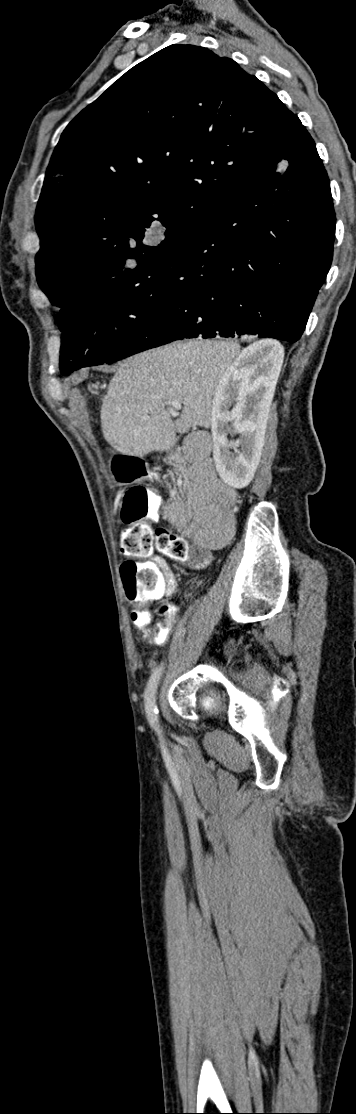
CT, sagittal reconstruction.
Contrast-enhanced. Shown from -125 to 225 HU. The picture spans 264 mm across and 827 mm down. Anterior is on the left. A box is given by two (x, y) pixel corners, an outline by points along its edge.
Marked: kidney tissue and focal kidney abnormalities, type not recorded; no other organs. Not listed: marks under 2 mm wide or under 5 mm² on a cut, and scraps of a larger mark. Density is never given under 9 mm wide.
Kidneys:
Left kidney tissue: outline (261, 339) (272, 339) (281, 347) (283, 347) (284, 362) (275, 389) (274, 405) (271, 409) (270, 419) (267, 424) (266, 438) (263, 445) (262, 456) (259, 460) (259, 465) (256, 470) (254, 479) (251, 484) (247, 487) (234, 489) (230, 488) (220, 478) (219, 473) (214, 464) (212, 449) (212, 432) (210, 427) (210, 418) (212, 416) (212, 404) (223, 377) (236, 361) (241, 352).
The left kidney shows no marked focal abnormality here.